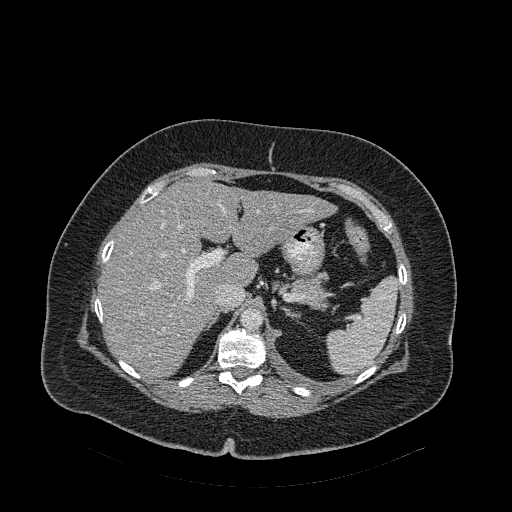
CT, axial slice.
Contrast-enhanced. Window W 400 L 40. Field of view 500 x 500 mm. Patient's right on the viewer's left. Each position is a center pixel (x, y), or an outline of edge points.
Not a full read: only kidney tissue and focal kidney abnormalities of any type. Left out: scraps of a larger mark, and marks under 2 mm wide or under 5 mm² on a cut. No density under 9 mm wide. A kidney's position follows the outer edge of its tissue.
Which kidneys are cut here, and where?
The slice lies above the level of the kidneys, by less than 3 cm; no kidney tissue is cut.
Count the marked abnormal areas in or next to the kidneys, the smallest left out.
None.